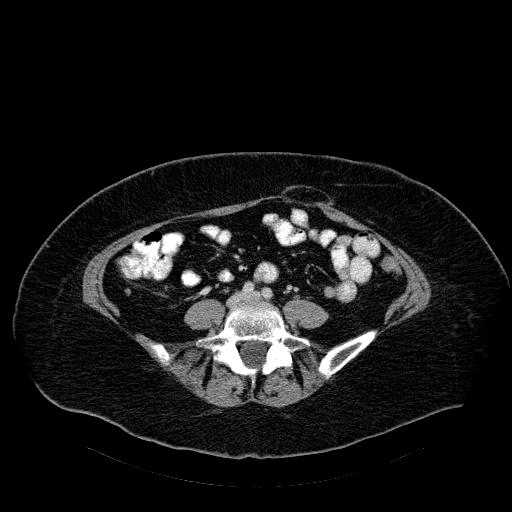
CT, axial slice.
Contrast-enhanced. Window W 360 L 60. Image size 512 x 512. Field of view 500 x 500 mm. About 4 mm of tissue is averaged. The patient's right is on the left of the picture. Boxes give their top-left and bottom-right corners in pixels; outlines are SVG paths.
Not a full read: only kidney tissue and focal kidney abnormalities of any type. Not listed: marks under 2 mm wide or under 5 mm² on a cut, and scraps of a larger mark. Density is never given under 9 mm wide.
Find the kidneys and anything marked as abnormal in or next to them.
The slice lies below the level of the kidneys, by roughly 6 cm; no kidney tissue is cut.